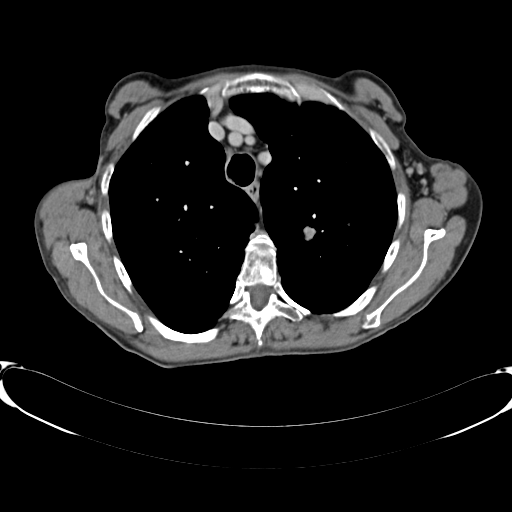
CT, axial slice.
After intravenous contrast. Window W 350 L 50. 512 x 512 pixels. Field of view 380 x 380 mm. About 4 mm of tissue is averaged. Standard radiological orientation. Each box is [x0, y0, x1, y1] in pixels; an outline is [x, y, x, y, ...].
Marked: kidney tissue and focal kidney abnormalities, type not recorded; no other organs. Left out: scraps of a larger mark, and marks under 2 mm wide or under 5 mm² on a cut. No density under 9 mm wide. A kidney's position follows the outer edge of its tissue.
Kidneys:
This slice is roughly 17 cm above the level of the kidneys and shows no kidney.